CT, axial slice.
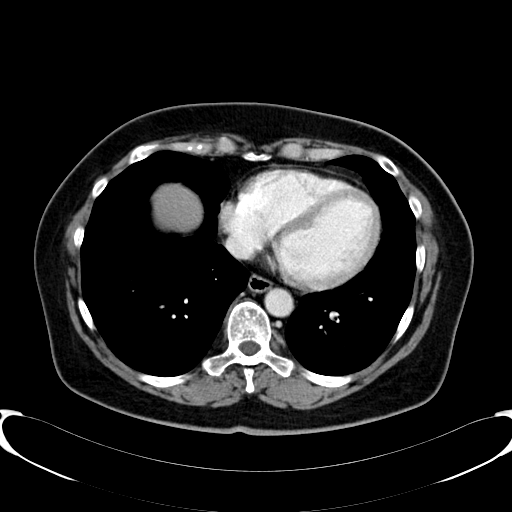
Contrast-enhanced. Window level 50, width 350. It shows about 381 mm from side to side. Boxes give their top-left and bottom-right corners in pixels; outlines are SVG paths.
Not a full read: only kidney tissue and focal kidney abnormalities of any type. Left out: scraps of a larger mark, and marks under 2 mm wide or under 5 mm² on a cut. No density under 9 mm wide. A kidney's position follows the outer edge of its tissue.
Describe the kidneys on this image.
This slice is roughly 9 cm above the level of the kidneys and shows no kidney.